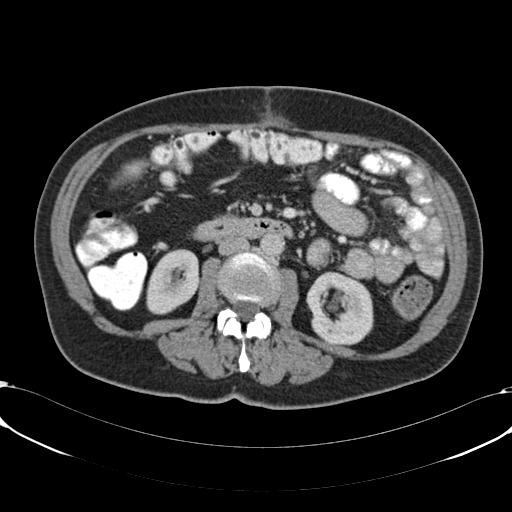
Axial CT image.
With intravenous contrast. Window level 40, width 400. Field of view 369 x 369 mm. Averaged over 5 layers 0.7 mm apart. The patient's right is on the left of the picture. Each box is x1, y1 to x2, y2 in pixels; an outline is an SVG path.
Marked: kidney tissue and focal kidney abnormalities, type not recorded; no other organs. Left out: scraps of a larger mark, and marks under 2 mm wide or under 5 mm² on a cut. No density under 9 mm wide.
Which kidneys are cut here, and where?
Right kidney tissue: outline M176 250H190L195 254L199 264V283L196 292L190 300L172 311L163 314L154 313L148 309L146 304V288L148 282L157 263L166 254Z, cut through its lower pole. Left kidney tissue: outline M326 272H337L356 280L368 290L371 296L373 303L374 325L372 330L360 342L348 345L333 344L322 339L313 329V315L307 305V293L315 280Z.
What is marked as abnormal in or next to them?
No focal abnormality is marked in either kidney on this image.